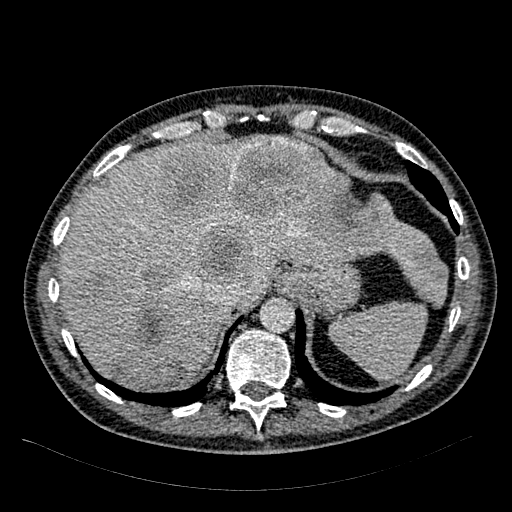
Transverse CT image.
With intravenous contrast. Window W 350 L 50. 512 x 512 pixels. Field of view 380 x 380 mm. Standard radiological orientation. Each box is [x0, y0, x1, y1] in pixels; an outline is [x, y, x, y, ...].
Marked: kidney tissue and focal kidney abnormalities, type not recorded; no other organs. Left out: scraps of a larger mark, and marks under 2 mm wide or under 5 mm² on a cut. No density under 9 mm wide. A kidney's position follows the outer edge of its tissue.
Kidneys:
No kidney is on this slice, which lies about 3 cm above the level of the kidneys.